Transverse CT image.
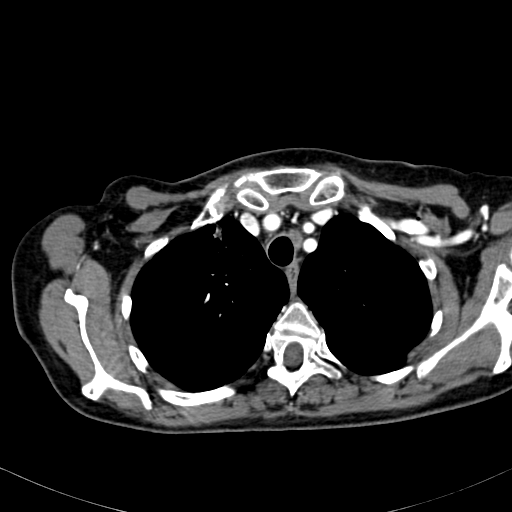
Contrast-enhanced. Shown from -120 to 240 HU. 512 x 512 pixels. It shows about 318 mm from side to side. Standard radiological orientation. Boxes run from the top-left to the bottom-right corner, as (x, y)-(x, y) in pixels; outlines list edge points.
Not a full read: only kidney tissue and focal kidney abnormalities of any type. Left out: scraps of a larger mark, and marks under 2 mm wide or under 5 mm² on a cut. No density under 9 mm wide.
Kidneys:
This slice is roughly 21 cm above the level of the kidneys and shows no kidney.